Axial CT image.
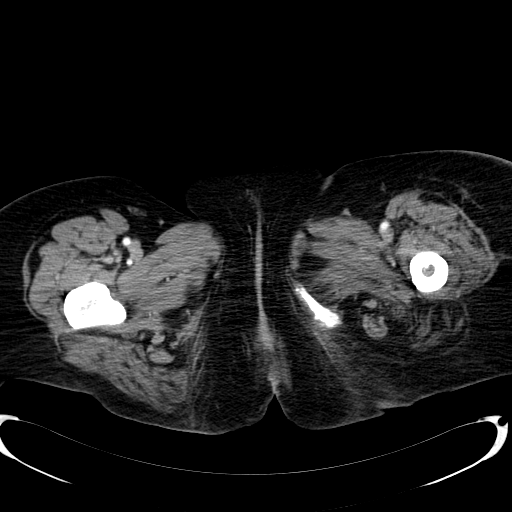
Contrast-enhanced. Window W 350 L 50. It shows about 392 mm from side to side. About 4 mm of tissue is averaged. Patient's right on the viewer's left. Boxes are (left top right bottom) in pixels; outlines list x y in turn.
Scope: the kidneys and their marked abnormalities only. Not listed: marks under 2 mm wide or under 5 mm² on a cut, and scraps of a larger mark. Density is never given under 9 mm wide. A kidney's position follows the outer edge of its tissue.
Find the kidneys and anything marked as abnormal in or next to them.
This slice is roughly 26 cm below the level of the kidneys and shows no kidney.